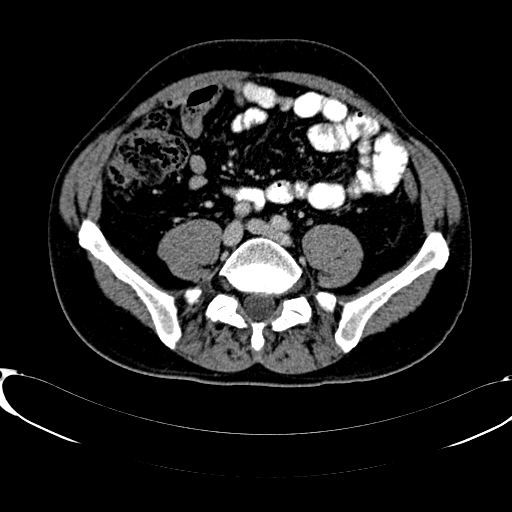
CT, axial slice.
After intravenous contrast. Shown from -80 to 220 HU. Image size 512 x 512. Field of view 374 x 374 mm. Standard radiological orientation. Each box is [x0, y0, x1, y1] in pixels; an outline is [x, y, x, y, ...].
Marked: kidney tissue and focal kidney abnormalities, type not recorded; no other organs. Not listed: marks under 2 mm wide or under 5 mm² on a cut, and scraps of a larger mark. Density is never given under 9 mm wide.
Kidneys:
This slice is roughly 6 cm below the level of the kidneys and shows no kidney.